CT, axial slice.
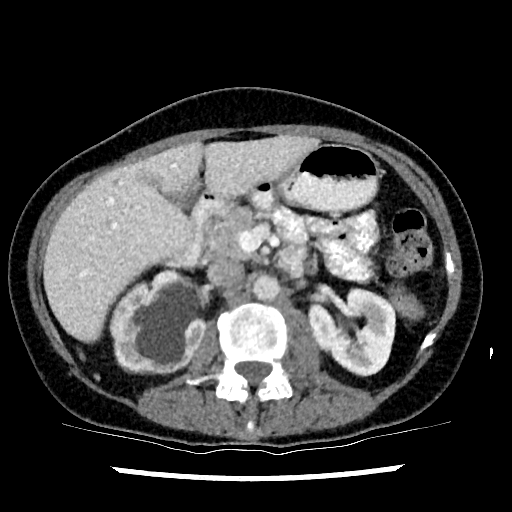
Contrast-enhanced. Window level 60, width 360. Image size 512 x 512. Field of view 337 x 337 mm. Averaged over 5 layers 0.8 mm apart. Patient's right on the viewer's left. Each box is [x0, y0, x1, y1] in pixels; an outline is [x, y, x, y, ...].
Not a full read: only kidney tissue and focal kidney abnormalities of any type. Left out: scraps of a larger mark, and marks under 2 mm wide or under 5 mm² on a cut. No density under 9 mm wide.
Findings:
Right kidney tissue: outline [138, 284, 147, 284, 147, 289, 153, 295, 153, 302, 147, 307, 139, 308, 135, 312, 135, 321, 143, 327, 137, 340, 137, 345, 140, 348, 141, 355, 149, 359, 154, 365, 166, 365, 167, 363, 180, 362, 185, 351, 185, 333, 194, 321, 205, 322, 204, 342, 199, 347, 193, 359, 184, 368, 179, 369, 178, 371, 173, 372, 172, 374, 156, 374, 155, 372, 129, 372, 127, 369, 123, 368, 120, 365, 119, 361, 117, 360, 117, 357, 115, 356, 114, 338, 112, 337, 111, 333, 111, 322, 112, 318, 114, 317, 114, 311, 119, 302]; the slice crosses its middle third. Left kidney tissue: outline [352, 289, 368, 290, 369, 292, 375, 293, 376, 295, 386, 299, 388, 302, 392, 304, 393, 309, 395, 310, 395, 317, 397, 318, 397, 325, 395, 326, 395, 339, 393, 340, 392, 351, 390, 352, 390, 357, 387, 361, 386, 366, 377, 374, 367, 375, 365, 377, 364, 375, 357, 375, 343, 368, 334, 360, 334, 358, 331, 356, 329, 352, 324, 351, 322, 347, 319, 345, 318, 340, 316, 339, 316, 335, 314, 334, 313, 328, 310, 324, 311, 307, 313, 305, 321, 305, 328, 311, 333, 320, 336, 322, 337, 327, 339, 328, 340, 335, 346, 337, 347, 339, 351, 339, 353, 342, 355, 342, 357, 337, 359, 336, 360, 331, 366, 326, 366, 319, 364, 316, 359, 316, 358, 314, 355, 314, 348, 308, 348, 293], at the level of its middle third.
No focal lesion is recorded in either kidney on this cut.